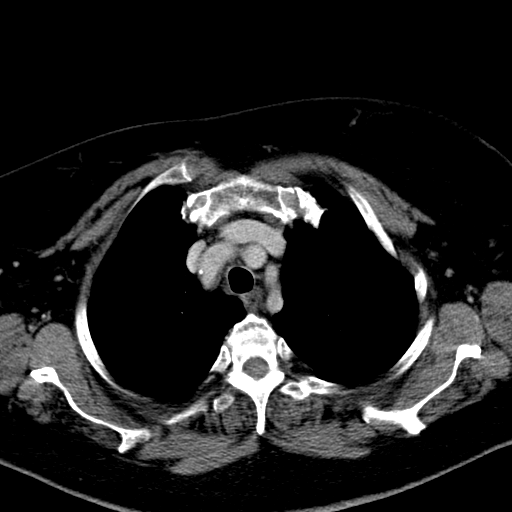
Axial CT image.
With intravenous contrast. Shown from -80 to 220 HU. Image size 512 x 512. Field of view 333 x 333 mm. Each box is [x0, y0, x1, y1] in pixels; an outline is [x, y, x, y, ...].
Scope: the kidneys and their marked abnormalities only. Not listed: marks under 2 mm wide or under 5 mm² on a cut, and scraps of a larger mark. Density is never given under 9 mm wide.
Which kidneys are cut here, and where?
No kidney is on this slice, which lies roughly 21 cm above the level of the kidneys.
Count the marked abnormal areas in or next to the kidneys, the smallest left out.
None.